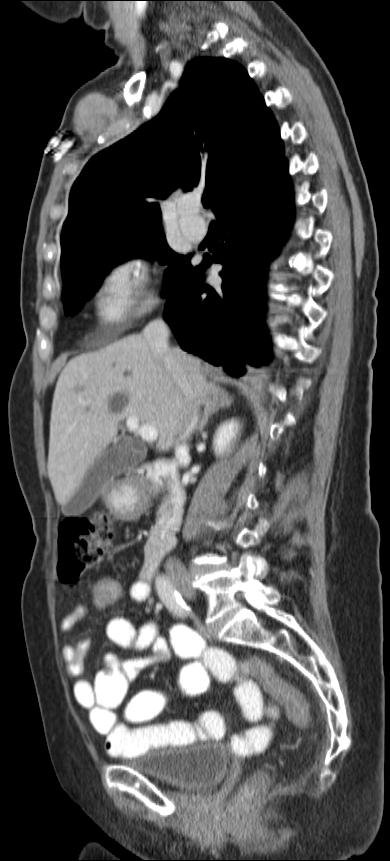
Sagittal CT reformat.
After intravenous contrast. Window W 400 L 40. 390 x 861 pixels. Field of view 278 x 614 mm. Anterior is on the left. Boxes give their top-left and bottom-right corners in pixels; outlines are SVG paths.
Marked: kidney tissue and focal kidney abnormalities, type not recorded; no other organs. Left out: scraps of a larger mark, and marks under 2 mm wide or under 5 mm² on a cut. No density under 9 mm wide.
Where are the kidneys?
Right kidney tissue: outline M231 421L236 422L238 425L237 437L230 448L222 454H217L215 450L216 434L219 428L223 424Z.
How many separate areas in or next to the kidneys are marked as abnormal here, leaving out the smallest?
None.
No focal abnormality is marked in the right kidney on this image.